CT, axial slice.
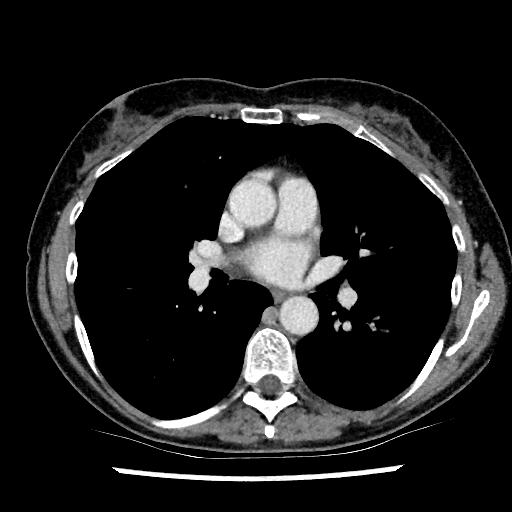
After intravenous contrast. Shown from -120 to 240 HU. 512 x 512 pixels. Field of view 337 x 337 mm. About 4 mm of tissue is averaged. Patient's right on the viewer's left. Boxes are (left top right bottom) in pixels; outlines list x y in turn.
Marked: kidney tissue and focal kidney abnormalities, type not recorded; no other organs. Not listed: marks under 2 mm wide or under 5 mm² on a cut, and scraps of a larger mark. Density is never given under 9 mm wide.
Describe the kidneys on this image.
The slice lies above the level of the kidneys, by roughly 14 cm; no kidney tissue is cut.